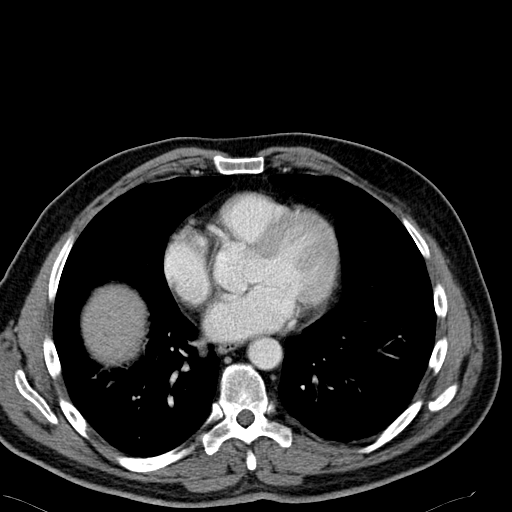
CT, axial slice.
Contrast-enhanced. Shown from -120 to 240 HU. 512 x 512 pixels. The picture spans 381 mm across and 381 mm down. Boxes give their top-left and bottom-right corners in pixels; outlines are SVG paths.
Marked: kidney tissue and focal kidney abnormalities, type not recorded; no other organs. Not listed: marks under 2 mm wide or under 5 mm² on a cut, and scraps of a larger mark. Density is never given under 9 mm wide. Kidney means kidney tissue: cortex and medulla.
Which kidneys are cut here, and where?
This slice is about 10 cm above the level of the kidneys and shows no kidney.
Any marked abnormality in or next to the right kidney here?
No.
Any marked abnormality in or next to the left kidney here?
No.